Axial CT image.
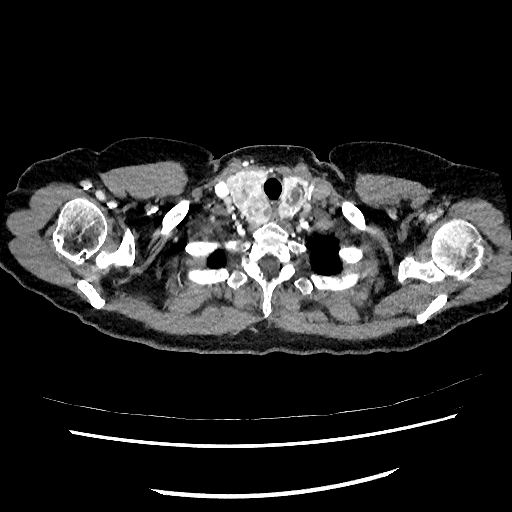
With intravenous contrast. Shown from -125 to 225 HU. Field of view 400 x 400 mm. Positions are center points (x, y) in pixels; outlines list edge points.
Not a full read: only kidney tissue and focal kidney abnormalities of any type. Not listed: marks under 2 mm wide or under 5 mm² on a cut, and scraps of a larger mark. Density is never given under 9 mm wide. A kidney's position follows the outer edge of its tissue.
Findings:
No kidney is on this slice, which lies roughly 24 cm above the level of the kidneys.